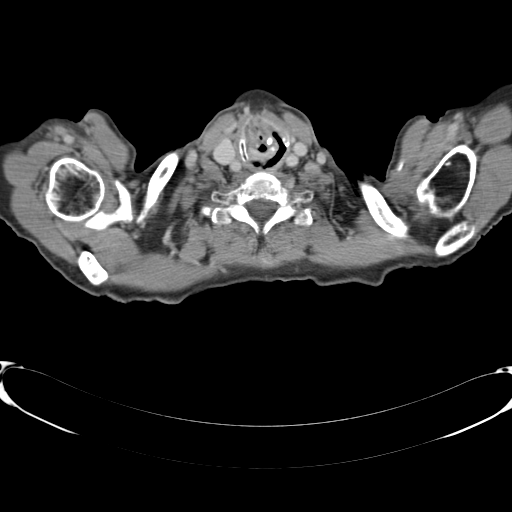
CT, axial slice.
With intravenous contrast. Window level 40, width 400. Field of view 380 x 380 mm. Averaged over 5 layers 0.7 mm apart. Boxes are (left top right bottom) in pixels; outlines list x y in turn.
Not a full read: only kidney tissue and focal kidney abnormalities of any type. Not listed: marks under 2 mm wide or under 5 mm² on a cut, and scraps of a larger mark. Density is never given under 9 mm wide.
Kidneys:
The slice lies above the level of the kidneys, by roughly 24 cm; no kidney tissue is cut.